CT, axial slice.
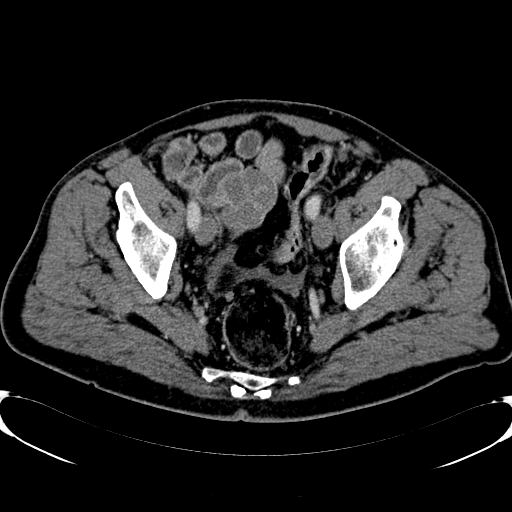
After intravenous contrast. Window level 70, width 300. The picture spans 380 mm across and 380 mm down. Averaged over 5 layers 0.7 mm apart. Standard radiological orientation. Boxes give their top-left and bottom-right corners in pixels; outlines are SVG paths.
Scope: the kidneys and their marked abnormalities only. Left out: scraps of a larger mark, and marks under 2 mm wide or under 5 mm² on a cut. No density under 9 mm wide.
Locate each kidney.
This slice is roughly 12 cm below the level of the kidneys and shows no kidney.
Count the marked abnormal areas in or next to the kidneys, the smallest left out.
None.